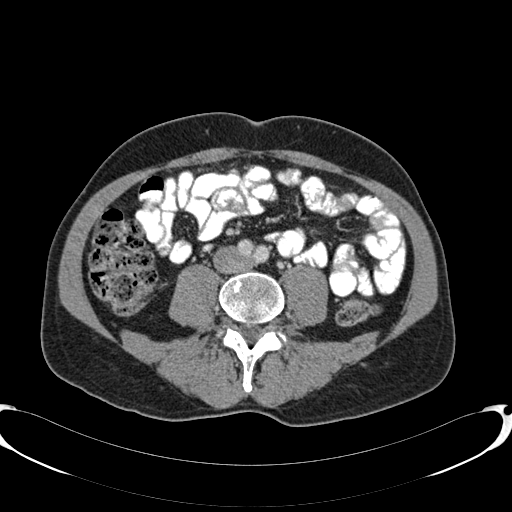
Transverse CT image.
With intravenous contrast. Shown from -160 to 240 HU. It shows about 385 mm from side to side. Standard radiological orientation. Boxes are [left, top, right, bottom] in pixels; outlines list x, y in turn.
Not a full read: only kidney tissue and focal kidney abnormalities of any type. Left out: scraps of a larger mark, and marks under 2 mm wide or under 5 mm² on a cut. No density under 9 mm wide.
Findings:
This slice is less than 3 cm below the level of the kidneys and shows no kidney.